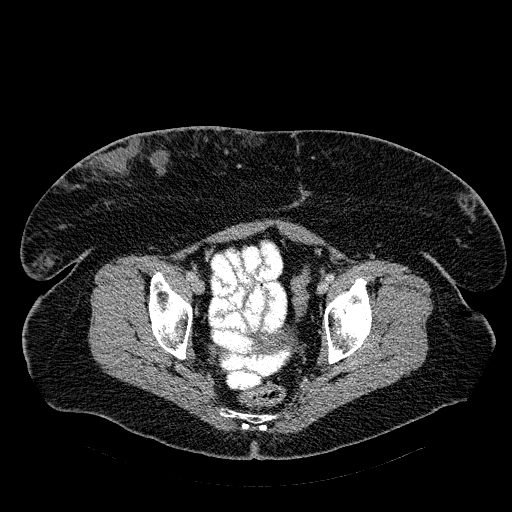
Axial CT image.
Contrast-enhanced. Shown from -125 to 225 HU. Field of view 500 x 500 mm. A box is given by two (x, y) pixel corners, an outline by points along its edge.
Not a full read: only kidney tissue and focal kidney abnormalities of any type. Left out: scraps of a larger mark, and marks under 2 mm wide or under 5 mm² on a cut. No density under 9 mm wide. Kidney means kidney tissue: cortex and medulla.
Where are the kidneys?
The slice lies below the level of the kidneys, by about 18 cm; no kidney tissue is cut.
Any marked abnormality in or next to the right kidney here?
No.
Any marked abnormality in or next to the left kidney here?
No.